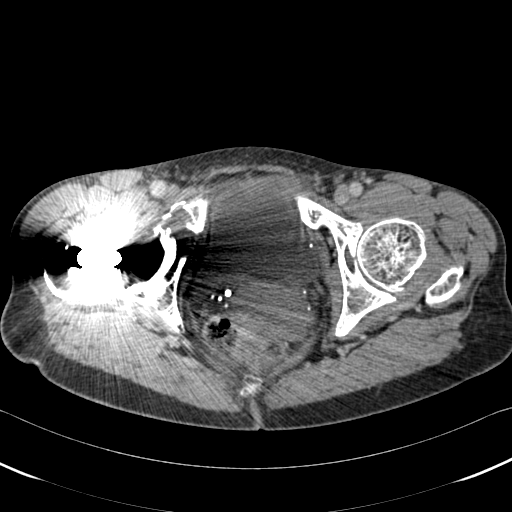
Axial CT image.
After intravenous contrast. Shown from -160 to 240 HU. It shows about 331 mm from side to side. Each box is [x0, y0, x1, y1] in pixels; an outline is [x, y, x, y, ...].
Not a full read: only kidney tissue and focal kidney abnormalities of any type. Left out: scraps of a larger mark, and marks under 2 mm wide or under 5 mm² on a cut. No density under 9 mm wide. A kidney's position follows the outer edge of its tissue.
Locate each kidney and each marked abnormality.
This slice is roughly 11 cm below the level of the kidneys and shows no kidney.